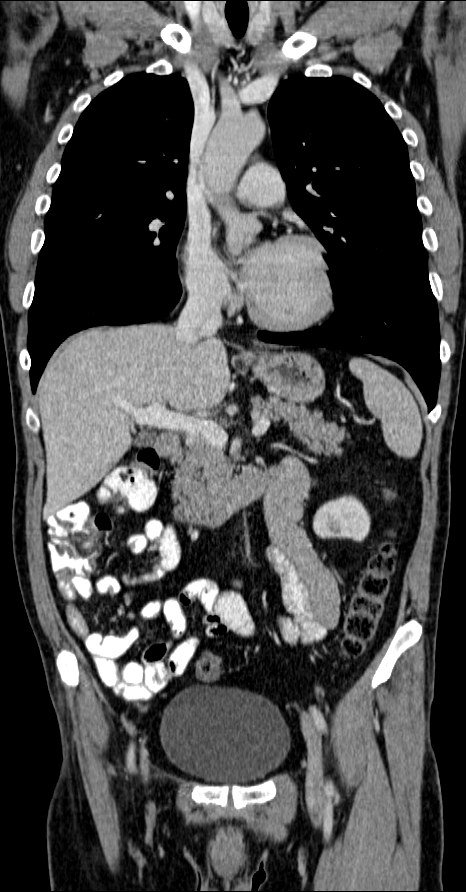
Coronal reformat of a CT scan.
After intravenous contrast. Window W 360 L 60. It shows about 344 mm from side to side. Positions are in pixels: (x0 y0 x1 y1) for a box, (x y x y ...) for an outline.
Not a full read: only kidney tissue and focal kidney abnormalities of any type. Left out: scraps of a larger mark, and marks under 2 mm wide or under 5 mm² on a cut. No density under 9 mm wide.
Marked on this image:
No right kidney on this image. Left kidney tissue: (311 494 372 544).